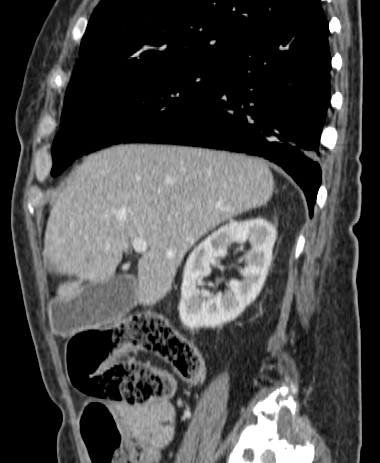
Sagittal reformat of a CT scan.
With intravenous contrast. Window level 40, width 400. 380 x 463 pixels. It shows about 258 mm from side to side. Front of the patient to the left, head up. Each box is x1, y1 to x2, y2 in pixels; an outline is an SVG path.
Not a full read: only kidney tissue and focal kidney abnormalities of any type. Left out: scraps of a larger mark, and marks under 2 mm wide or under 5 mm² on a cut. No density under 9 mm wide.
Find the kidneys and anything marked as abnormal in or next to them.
The right renal parenchyma is at x1=178 y1=215 x2=278 y2=332.
The right kidney shows no marked focal abnormality here.